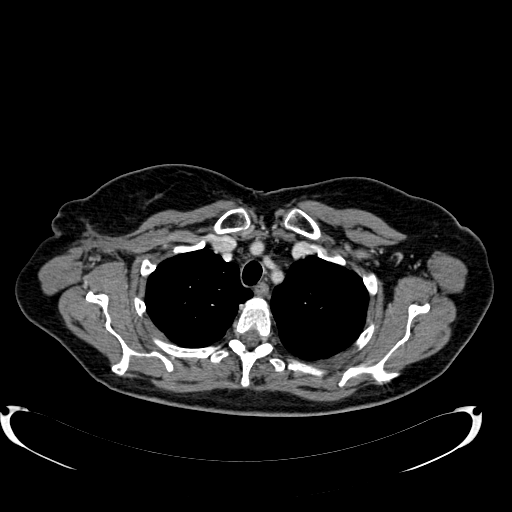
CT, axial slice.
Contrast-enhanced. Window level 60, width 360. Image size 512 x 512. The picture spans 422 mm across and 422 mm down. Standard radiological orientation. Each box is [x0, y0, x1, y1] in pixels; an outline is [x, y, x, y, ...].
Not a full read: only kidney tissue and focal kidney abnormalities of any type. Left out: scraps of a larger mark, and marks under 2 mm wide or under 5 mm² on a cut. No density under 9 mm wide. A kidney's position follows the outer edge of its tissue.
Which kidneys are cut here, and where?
The slice lies above the level of the kidneys, by roughly 19 cm; no kidney tissue is cut.
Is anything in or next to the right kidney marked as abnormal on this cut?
No.
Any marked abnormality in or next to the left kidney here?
No.